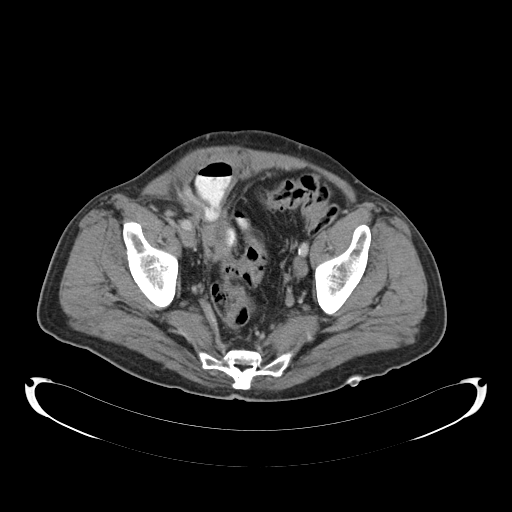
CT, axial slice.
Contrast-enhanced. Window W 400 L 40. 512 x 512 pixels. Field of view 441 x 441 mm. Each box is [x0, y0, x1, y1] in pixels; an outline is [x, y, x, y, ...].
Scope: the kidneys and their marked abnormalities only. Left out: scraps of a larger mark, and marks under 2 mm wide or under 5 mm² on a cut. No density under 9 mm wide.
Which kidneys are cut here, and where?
No kidney is on this slice, which lies roughly 8 cm below the level of the kidneys.
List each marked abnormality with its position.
None.